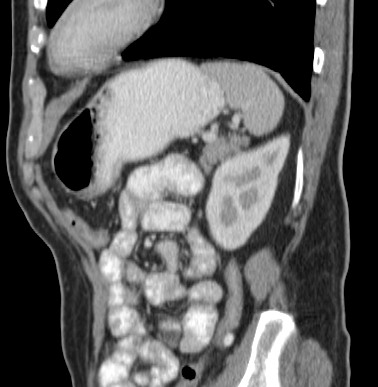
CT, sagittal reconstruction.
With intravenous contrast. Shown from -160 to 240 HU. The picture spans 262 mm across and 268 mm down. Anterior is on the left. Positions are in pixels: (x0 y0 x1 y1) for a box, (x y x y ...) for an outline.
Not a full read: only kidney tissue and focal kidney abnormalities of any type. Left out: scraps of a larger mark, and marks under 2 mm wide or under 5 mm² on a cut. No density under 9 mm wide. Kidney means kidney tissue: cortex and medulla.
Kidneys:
Left kidney tissue: (204 134 291 252).
The left kidney shows no marked focal abnormality here.